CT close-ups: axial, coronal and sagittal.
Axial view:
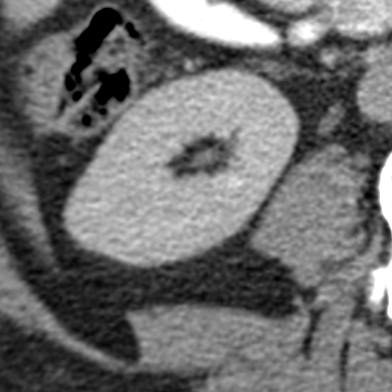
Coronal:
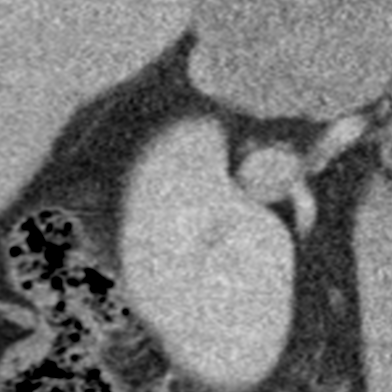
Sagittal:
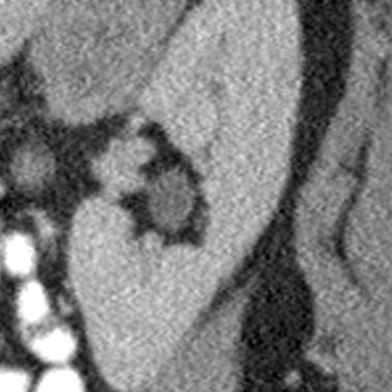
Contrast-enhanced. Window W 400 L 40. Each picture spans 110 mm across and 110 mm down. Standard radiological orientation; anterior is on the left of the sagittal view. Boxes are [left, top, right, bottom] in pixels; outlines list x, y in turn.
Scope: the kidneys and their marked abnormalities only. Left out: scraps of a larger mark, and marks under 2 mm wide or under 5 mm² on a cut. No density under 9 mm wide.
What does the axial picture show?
The right renal parenchyma is at [61, 71, 304, 265].
No focal abnormality is marked in the right kidney on this image.
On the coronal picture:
The right renal parenchyma is at [118, 121, 296, 391].
No focal abnormality is marked in the right kidney on this image.
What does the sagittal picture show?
Right kidney [63, 0, 305, 391].
No abnormality is recorded in the right kidney on this cut.